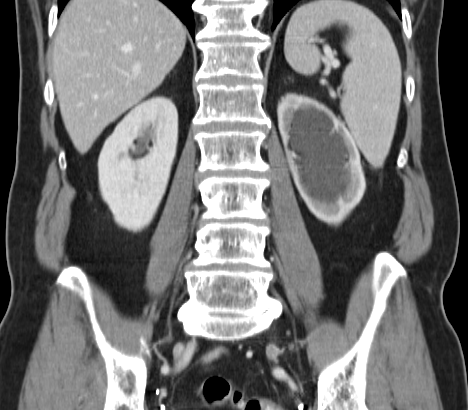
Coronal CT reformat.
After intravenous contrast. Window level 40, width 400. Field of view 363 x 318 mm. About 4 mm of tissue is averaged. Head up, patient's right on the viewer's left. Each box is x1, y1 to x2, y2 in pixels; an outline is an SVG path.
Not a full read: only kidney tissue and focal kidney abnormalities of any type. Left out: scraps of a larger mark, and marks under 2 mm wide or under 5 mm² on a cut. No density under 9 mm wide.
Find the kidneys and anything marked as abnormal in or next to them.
Right kidney x1=96 y1=95 x2=180 y2=231. Left kidney tissue: x1=275 y1=91 x2=368 y2=226.
No focal abnormality is marked in either kidney on this image.